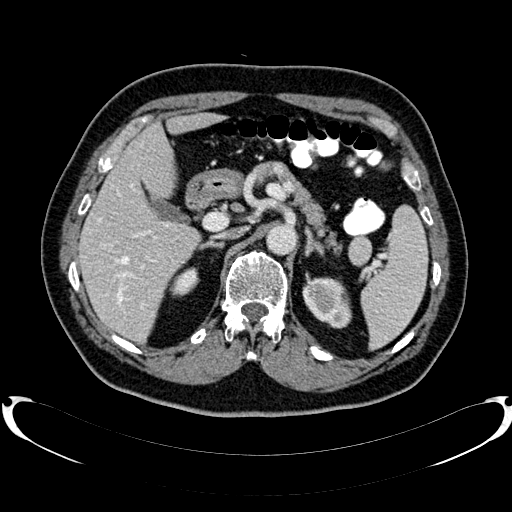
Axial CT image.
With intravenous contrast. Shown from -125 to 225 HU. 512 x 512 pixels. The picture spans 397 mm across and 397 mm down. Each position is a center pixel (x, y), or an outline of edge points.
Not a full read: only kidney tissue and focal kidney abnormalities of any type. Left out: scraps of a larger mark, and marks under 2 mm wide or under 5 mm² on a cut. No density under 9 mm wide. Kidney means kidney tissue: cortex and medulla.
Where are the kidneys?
Right kidney tissue: outline (189, 269) (194, 269) (198, 272) (199, 278) (197, 282) (190, 289) (178, 295) (173, 294) (171, 292) (171, 286) (174, 280) (182, 273); the slice crosses its upper pole. Left kidney tissue: outline (315, 279) (331, 279) (339, 281) (346, 290) (348, 305) (350, 306) (351, 311) (351, 319) (350, 322) (343, 328) (333, 328) (327, 322) (317, 319) (304, 302) (304, 286) (307, 284) (308, 281), cut through its upper pole.
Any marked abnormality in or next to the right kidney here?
No. The right kidney shows no marked focal lesion here.
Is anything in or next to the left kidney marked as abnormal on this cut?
No. No focal abnormality is marked in the left kidney on this image.